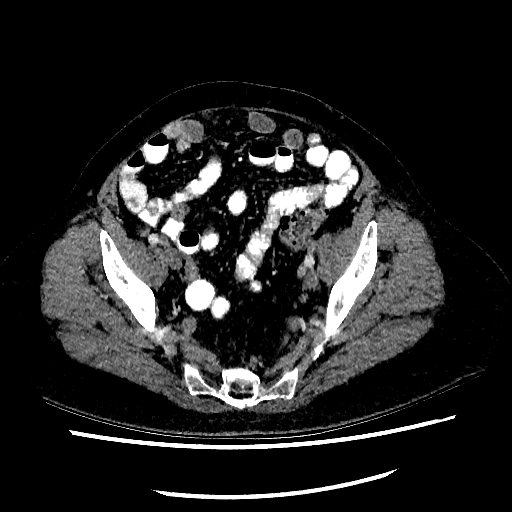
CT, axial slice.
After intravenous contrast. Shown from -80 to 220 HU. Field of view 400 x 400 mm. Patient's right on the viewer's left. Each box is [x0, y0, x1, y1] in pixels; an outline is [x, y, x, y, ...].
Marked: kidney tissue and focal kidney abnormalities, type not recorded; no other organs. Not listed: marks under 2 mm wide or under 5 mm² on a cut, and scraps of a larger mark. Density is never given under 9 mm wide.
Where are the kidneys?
No kidney is on this slice, which lies roughly 8 cm below the level of the kidneys.
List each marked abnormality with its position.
None.